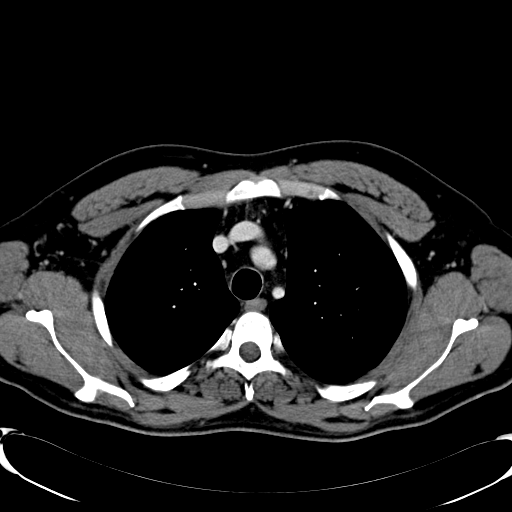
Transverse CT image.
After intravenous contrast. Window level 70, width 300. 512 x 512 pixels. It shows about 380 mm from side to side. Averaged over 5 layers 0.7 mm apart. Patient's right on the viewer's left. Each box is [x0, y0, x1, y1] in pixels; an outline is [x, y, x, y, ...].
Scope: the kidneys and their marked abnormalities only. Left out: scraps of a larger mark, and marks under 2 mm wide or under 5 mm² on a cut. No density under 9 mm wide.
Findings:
This slice is roughly 19 cm above the level of the kidneys and shows no kidney.